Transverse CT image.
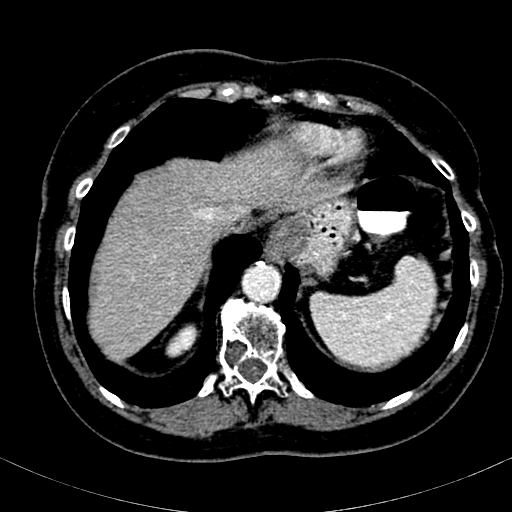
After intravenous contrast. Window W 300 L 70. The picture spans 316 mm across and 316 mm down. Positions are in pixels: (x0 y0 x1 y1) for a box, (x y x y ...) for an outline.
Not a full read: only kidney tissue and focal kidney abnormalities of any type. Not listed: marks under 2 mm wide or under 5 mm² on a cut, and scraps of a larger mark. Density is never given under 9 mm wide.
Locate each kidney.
Right kidney tissue: (165 324 198 358); the slice crosses its upper pole. The left kidney is not seen on this cut.
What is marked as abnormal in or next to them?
No focal lesion is recorded in the right kidney on this cut.